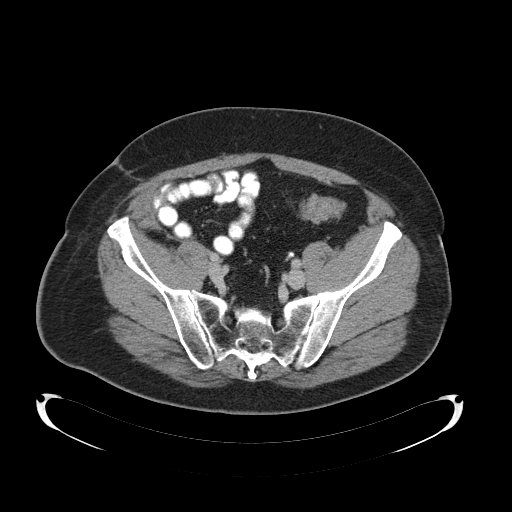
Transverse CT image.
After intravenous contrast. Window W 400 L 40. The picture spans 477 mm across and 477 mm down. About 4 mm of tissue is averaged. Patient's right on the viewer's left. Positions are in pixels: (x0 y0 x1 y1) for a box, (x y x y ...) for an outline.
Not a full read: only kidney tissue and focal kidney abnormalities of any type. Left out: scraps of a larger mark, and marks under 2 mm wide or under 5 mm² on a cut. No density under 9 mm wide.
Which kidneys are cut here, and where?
This slice is roughly 12 cm below the level of the kidneys and shows no kidney.
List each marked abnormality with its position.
None.